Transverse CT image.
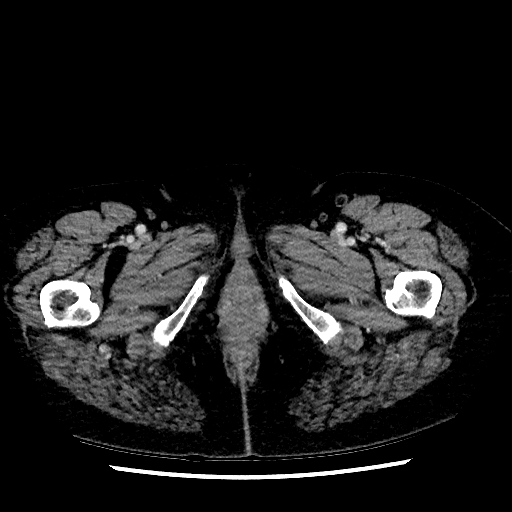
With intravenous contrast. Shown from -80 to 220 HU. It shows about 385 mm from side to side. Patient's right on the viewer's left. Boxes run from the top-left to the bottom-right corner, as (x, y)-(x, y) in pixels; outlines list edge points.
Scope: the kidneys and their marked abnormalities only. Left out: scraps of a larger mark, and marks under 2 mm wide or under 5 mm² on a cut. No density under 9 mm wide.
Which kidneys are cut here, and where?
No kidney is on this slice, which lies roughly 24 cm below the level of the kidneys.
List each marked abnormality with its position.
None.